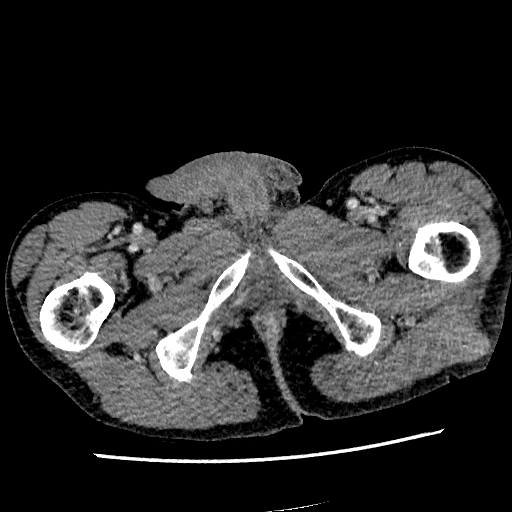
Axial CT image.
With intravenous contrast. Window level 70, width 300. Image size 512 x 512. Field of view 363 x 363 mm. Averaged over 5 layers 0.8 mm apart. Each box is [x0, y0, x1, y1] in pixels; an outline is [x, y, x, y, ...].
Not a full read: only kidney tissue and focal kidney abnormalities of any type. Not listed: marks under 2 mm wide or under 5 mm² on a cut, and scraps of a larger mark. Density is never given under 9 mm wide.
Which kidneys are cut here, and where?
No kidney is on this slice, which lies about 20 cm below the level of the kidneys.
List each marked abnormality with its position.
None.